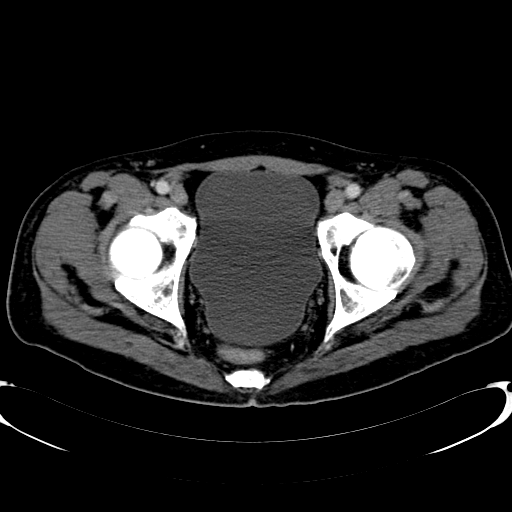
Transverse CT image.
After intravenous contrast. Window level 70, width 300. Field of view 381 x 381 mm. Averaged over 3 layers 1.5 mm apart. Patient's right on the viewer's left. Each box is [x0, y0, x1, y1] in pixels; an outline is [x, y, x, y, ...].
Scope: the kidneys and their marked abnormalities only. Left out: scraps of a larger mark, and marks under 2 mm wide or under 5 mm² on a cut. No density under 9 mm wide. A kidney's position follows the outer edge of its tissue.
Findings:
This slice is about 18 cm below the level of the kidneys and shows no kidney.